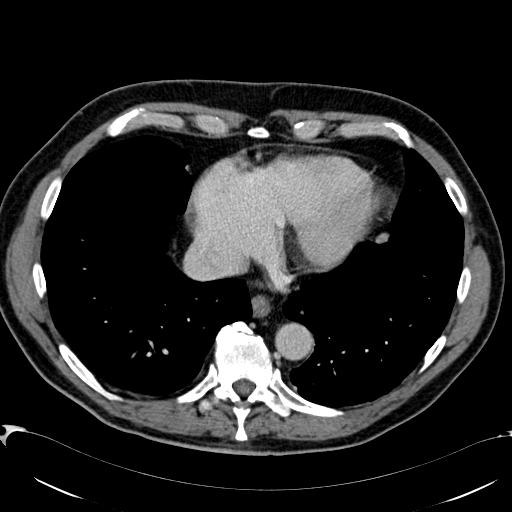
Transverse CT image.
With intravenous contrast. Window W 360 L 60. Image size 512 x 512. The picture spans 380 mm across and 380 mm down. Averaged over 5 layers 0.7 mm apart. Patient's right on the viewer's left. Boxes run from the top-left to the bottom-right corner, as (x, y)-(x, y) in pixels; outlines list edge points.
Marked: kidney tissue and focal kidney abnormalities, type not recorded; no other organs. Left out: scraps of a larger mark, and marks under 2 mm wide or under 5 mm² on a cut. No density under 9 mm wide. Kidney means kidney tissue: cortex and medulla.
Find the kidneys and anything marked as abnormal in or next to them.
The slice lies above the level of the kidney, by roughly 7 cm; no kidney tissue is cut.